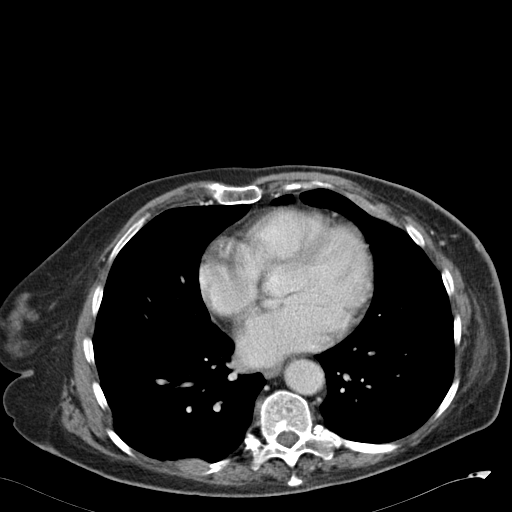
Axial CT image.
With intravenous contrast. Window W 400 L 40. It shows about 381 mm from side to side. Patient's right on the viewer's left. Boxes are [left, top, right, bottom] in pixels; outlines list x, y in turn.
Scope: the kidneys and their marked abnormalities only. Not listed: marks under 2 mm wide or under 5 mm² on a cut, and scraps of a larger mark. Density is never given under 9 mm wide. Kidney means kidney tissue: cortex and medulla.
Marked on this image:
The slice lies above the level of the kidneys, by roughly 6 cm; no kidney tissue is cut.